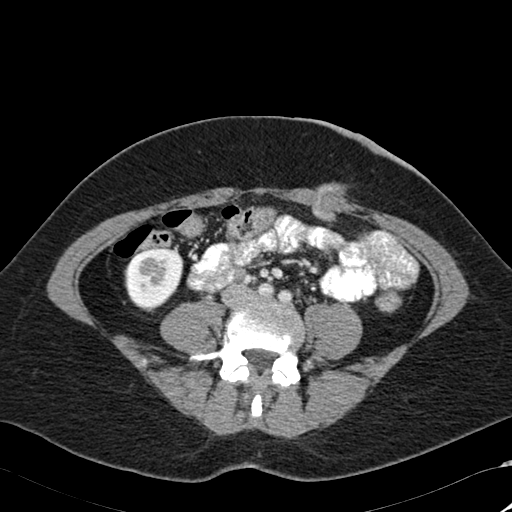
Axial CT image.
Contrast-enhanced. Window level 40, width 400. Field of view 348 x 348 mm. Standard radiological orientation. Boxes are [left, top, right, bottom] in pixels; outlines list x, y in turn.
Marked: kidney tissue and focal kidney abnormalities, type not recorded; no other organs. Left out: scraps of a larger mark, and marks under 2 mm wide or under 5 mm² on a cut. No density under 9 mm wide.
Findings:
Right kidney tissue: outline [156, 249, 171, 250, 180, 255, 182, 259, 181, 277, 174, 292, 164, 302, 154, 307, 142, 307, 135, 304, 128, 294, 126, 284, 126, 268, 128, 263, 135, 256, 147, 250], cut through its lower third. No left kidney on this image.
No focal abnormality is marked in the right kidney on this image.